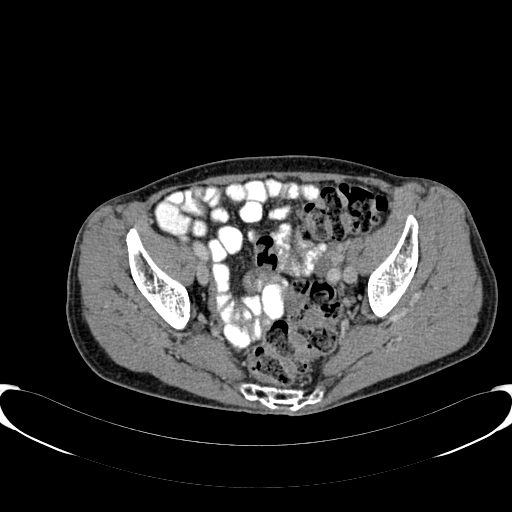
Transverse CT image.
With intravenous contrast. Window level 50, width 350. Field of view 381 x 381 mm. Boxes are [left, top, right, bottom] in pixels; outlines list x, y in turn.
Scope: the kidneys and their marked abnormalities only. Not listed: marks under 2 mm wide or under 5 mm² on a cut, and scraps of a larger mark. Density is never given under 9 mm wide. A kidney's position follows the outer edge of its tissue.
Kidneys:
The slice lies below the level of the kidneys, by roughly 9 cm; no kidney tissue is cut.